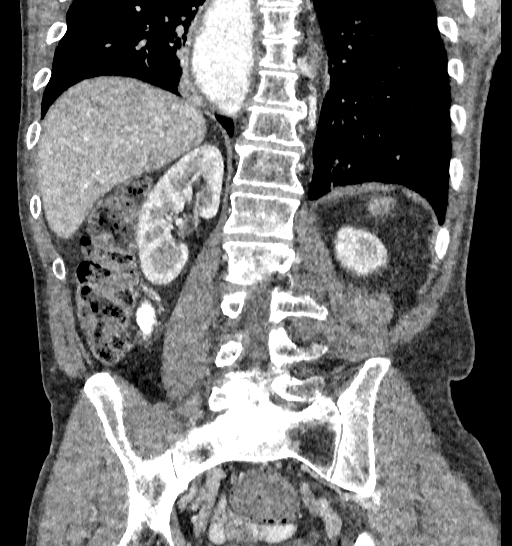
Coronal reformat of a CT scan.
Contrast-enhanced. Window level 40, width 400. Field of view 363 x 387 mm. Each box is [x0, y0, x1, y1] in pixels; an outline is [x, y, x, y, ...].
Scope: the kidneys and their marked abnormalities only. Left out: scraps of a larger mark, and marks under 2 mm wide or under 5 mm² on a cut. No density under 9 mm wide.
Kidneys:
Right kidney tissue: [136, 141, 226, 288]. Left kidney tissue: [334, 225, 388, 275].
Right renal focal lesion, at [152, 225, 164, 236]; only its edge is cut here.
No focal lesion is recorded in the left kidney on this cut.